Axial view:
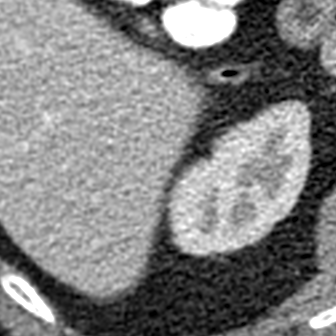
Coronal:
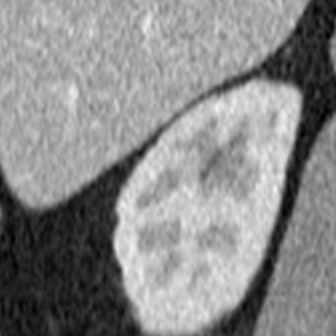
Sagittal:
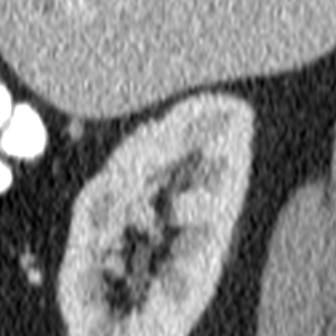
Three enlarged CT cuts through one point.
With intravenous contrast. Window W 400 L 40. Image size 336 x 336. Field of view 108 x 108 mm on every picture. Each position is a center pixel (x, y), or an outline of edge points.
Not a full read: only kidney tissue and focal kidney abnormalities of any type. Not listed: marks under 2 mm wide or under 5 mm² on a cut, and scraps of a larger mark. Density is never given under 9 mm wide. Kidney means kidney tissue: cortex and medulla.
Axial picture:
Right kidney tissue: outline (283, 103) (301, 104) (306, 110) (306, 117) (309, 121) (309, 156) (306, 159) (306, 175) (301, 183) (301, 190) (293, 209) (289, 213) (281, 216) (279, 220) (272, 225) (269, 233) (263, 239) (258, 242) (250, 242) (245, 247) (227, 248) (220, 253) (215, 253) (210, 256) (196, 256) (192, 253) (179, 252) (189, 250) (190, 249) (182, 248) (175, 241) (175, 231) (173, 229) (173, 192) (178, 179) (189, 168) (212, 156) (218, 147) (218, 142) (235, 125) (242, 125) (248, 120) (257, 119) (267, 114) (271, 107), cut through its upper third.
No focal abnormality is recorded in the right kidney on this cut.
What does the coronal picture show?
Right kidney tissue: outline (258, 77) (279, 81) (286, 85) (293, 85) (297, 88) (301, 97) (300, 121) (287, 152) (287, 168) (283, 177) (283, 187) (278, 210) (269, 240) (240, 293) (237, 303) (229, 315) (191, 334) (157, 333) (152, 326) (147, 324) (134, 312) (123, 282) (124, 270) (114, 253) (116, 210) (122, 195) (123, 185) (131, 179) (137, 163) (145, 158) (146, 153) (163, 137) (167, 129) (174, 123) (211, 95) (226, 94).
No focal abnormality is recorded in the right kidney on this cut.
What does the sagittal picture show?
Right kidney tissue: outline (191, 95) (226, 95) (236, 103) (242, 105) (253, 118) (253, 161) (248, 173) (244, 201) (238, 211) (231, 238) (226, 247) (227, 252) (209, 289) (205, 313) (185, 335) (69, 335) (58, 301) (58, 270) (63, 265) (66, 256) (66, 246) (80, 194) (85, 190) (101, 167) (122, 148) (129, 137) (141, 127) (153, 123) (cut off by the picture's edge).
The right kidney shows no marked focal abnormality here.